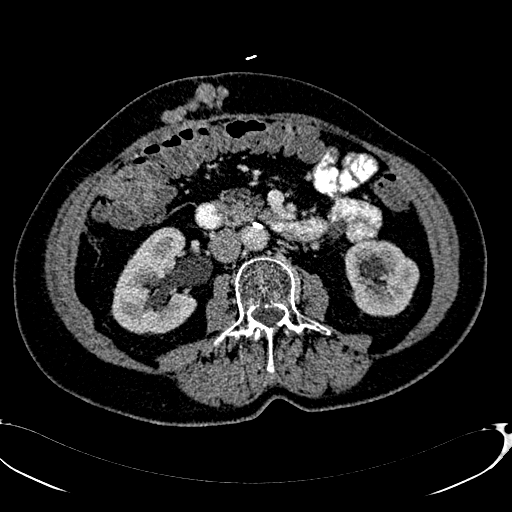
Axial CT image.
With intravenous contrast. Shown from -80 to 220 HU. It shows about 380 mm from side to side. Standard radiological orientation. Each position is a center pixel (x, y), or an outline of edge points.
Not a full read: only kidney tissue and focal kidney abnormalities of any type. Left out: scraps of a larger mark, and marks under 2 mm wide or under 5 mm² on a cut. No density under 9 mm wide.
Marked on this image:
Right kidney tissue: outline (162, 228) (178, 229) (184, 236) (184, 245) (181, 248) (180, 252) (174, 258) (172, 263) (163, 272) (156, 276) (146, 287) (148, 289) (148, 299) (144, 309) (144, 312) (159, 313) (177, 293) (184, 294) (192, 299) (195, 299) (196, 309) (182, 326) (175, 328) (169, 332) (137, 334) (123, 327) (115, 317) (112, 316) (112, 300) (114, 298) (119, 277) (131, 261) (131, 259) (144, 243) (149, 240) (152, 234). Left kidney tissue: outline (368, 241) (387, 241) (389, 244) (394, 244) (398, 249) (400, 249) (407, 260) (413, 262) (417, 266) (419, 277) (408, 304) (401, 311) (391, 315) (373, 315) (362, 310) (356, 303) (356, 294) (347, 278) (345, 261) (346, 253) (352, 246), at the level of its lower pole.
No focal abnormality is marked in either kidney on this image.